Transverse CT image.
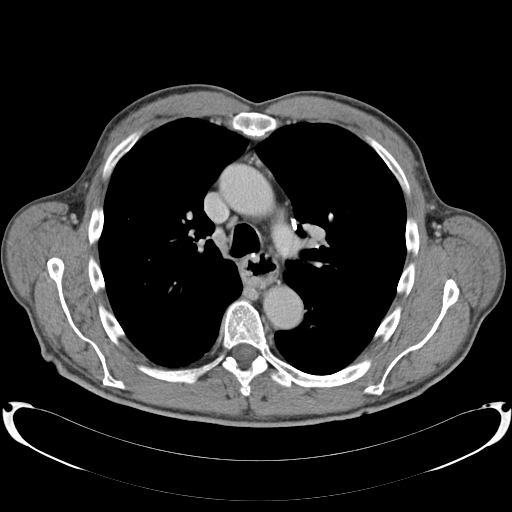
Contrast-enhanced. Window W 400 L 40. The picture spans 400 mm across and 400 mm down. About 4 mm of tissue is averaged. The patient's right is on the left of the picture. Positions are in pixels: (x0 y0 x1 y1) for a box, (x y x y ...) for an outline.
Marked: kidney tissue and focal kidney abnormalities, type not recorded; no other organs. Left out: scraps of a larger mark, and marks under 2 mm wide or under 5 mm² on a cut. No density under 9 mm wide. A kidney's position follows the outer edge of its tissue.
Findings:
This slice is roughly 12 cm above the level of the kidneys and shows no kidney.